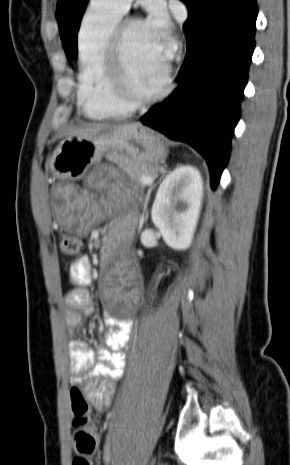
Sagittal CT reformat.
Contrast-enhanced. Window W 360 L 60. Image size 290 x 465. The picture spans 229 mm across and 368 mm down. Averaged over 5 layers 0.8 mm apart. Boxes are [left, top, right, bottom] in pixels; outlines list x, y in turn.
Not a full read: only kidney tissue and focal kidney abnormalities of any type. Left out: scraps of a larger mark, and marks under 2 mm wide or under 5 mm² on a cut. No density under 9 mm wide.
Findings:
The left renal parenchyma is at [149, 164, 205, 252].
1.1 x 1.0 cm focal abnormality of the left kidney, at [173, 199, 189, 214]; mean about 30 HU, hypodense to the adjacent parenchyma (130 HU).